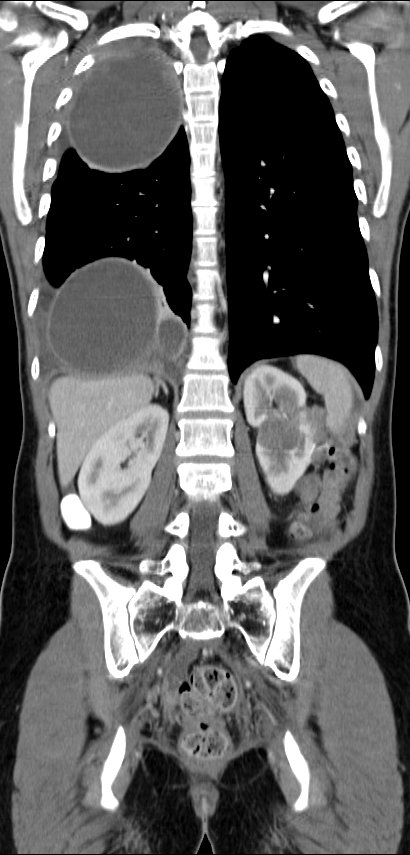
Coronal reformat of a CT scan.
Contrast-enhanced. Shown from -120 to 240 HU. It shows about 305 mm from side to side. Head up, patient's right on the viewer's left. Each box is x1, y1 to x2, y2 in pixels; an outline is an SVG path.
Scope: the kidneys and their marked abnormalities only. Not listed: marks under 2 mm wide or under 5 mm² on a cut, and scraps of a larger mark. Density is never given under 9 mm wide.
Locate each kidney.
The right renal parenchyma is at x1=76 y1=403 x2=171 y2=526. Left kidney tissue: in two parts, outline M264 365H271L284 371L294 377L302 385L306 395L305 407L289 406L285 410H282L279 413V415L272 413L269 419L261 425L254 427L249 422L246 413L243 390L250 374L259 367Z and outline M301 415H309L310 420L313 424V441L310 449V462L290 492L286 496H277L270 488L266 475L259 462L256 452L257 442H261L260 444L267 449L272 450V454L274 457L270 459L272 461H283V458L287 456V455L284 452L294 447H298L301 441L298 433V424L302 420L299 416Z.
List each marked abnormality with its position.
- Focal lesion of the left kidney, 65 mm, outline M287 406L322 407L326 411V416L324 418L326 426L330 429L338 430L339 433L343 435H329L325 441L314 442L312 439L313 425L310 422V417L308 415H302L299 417L302 421L298 425V432L301 439L299 447L287 450L284 452L287 454V457L283 459L284 461H271L270 458L274 456L271 455L272 451L260 445L261 443L257 441L259 431L256 426L260 425L265 420L268 419L270 413L278 415L279 412L281 410H284Z; about 55 HU inside, darker than the nearby kidney tissue (about 110 HU).
- Focal lesion of the left kidney, 36 mm, outline M309 473H316L317 478L319 480H335L341 484H344L338 487L335 490H330L327 492H321L317 495L318 498H314L312 500V502L309 504H303L301 502V498L296 493L300 490L295 486H301L303 485L298 482L308 481H309L308 480L303 479L306 474Z; attenuation near 55 HU, hypodense to the adjacent parenchyma (160 HU).
- 15 mm focal lesion of the left kidney, at x1=309 y1=447 x2=325 y2=469; mean about 60 HU, darker than the nearby kidney tissue (about 160 HU).
- The left kidney has a focal lesion of 13 mm, at x1=340 y1=418 x2=356 y2=434; separate from the kidney tissue on this cut, joined to it elsewhere; about 65 HU inside.
The right kidney shows no marked focal lesion here.